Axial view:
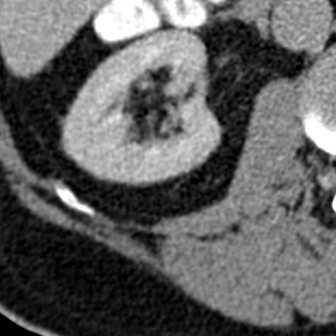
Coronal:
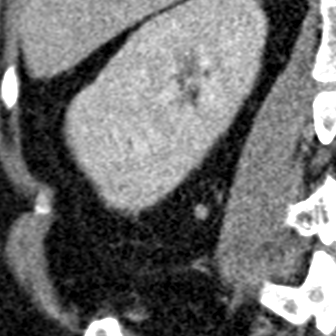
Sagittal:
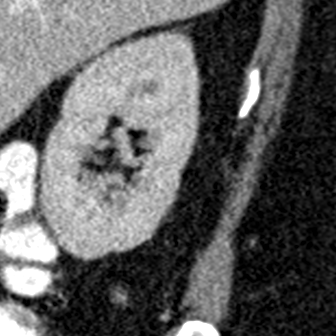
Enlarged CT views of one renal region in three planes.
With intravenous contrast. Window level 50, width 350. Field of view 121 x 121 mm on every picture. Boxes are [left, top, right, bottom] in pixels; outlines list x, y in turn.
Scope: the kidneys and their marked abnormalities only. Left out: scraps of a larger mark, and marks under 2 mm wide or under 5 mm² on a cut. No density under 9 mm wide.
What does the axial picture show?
The right renal parenchyma is at [60, 27, 221, 185].
No focal abnormality is recorded in the right kidney on this cut.
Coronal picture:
The right renal parenchyma is at [62, 0, 266, 214].
No focal abnormality is recorded in the right kidney on this cut.
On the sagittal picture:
Right kidney tissue: [37, 32, 203, 263].
The right kidney shows no marked focal abnormality here.